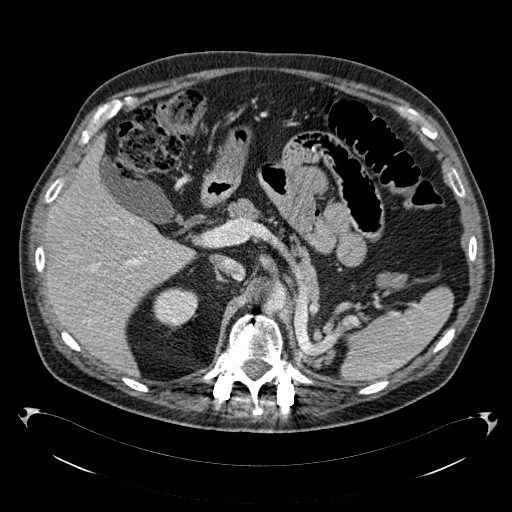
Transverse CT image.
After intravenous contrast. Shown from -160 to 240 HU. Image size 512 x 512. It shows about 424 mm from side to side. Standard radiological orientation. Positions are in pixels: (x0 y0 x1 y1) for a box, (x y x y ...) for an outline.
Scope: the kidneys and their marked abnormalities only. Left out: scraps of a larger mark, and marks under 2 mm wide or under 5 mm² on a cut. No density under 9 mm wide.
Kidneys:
Right kidney (153 288 198 326), at the level of its upper third. No left kidney on this image.
No lesion is recorded in the right kidney on this cut.